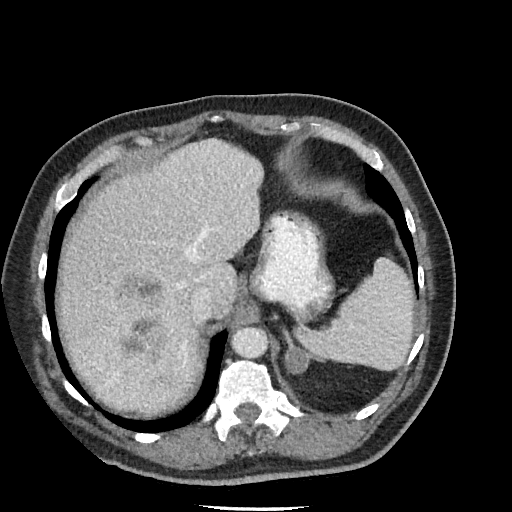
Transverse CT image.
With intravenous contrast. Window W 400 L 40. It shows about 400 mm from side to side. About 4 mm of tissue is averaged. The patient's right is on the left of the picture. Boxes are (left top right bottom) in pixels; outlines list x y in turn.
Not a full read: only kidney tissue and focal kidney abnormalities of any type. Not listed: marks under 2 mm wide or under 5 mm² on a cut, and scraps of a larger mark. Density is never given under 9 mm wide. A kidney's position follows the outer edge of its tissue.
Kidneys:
This slice is less than 3 cm above the level of the kidney and shows no kidney.